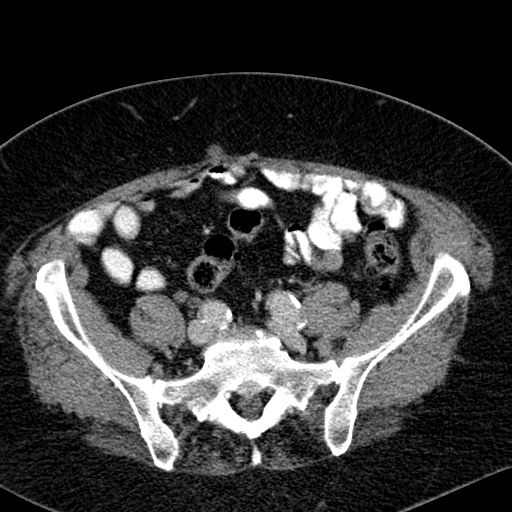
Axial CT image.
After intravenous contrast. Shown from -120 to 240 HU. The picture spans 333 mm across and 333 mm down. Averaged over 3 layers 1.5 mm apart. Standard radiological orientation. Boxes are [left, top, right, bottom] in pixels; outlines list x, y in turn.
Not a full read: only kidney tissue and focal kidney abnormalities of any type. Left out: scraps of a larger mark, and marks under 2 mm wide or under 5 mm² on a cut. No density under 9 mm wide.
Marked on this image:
This slice is roughly 6 cm below the level of the kidneys and shows no kidney.